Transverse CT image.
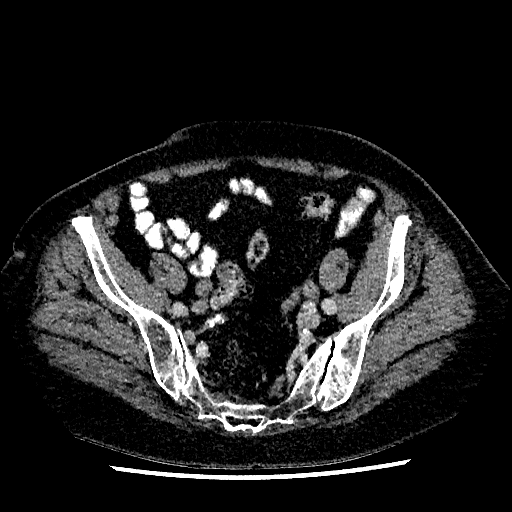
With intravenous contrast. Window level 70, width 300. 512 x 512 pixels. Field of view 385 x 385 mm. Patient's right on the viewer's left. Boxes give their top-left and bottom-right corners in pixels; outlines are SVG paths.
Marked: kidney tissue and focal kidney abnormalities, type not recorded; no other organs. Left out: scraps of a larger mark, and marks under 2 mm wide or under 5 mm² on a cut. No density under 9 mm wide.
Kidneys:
The slice lies below the level of the kidneys, by roughly 10 cm; no kidney tissue is cut.